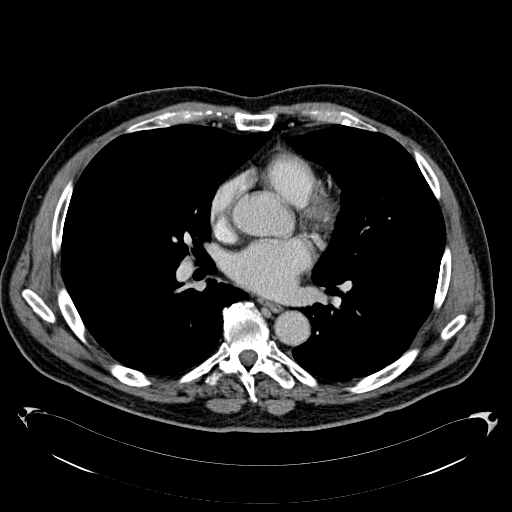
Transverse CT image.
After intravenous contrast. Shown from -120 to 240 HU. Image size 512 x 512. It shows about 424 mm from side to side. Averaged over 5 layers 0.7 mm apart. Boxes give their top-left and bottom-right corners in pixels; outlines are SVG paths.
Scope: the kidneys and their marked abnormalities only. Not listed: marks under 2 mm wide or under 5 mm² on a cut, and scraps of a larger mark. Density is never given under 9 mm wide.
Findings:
The slice lies above the level of the kidney, by about 13 cm; no kidney tissue is cut.